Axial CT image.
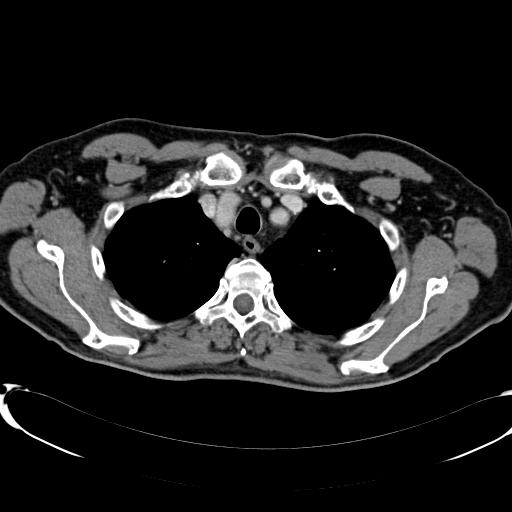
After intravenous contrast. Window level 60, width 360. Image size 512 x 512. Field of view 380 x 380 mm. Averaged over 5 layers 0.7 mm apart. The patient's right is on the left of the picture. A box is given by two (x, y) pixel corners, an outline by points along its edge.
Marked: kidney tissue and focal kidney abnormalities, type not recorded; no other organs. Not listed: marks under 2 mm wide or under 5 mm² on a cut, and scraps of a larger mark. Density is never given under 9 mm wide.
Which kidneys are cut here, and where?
No kidney is on this slice, which lies roughly 27 cm above the level of the kidney.
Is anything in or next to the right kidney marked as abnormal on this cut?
No.
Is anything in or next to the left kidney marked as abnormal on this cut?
No.